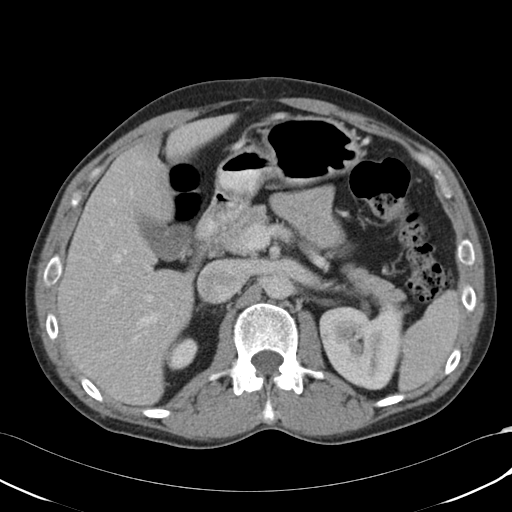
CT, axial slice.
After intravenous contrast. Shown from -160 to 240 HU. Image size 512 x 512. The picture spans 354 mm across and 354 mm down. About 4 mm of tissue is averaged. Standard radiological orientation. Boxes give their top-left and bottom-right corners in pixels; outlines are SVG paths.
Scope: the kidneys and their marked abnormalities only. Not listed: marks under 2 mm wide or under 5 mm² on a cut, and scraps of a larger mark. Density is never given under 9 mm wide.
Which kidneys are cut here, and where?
Right kidney x1=168 y1=337 x2=199 y2=370, at the level of its upper third. The left renal parenchyma is at x1=318 y1=305 x2=404 y2=392, cut through its upper third.
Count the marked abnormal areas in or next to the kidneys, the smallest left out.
None to list on this cut.
No abnormality is recorded in the right kidney on this cut.